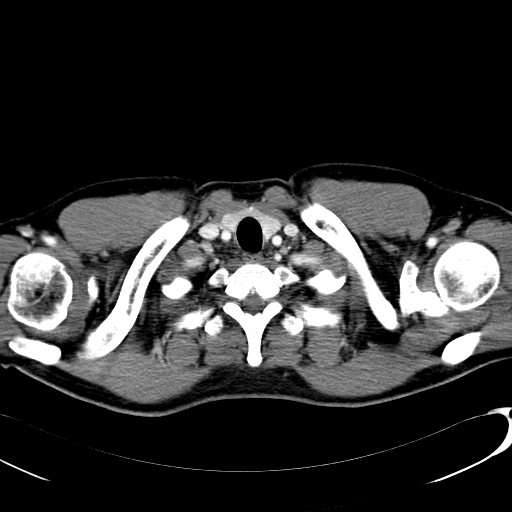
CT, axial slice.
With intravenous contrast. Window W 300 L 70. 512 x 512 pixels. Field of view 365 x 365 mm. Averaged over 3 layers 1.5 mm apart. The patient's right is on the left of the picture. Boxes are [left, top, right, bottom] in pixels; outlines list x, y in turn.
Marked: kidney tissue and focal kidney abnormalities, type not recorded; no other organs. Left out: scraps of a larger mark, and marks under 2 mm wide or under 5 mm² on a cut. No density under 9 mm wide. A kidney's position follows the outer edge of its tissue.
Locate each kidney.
No kidney is on this slice, which lies roughly 28 cm above the level of the kidneys.
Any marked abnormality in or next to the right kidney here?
No.
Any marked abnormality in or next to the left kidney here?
No.